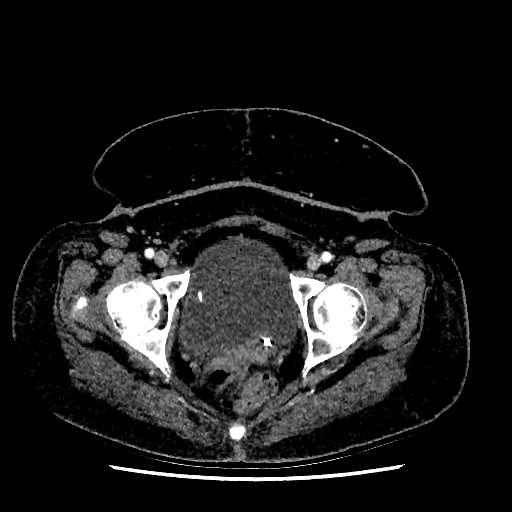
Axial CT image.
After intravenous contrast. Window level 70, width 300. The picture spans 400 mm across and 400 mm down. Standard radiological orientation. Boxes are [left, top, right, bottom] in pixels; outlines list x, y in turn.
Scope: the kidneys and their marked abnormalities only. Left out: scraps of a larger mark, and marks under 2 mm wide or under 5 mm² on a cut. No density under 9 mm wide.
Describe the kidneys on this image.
The slice lies below the level of the kidneys, by about 14 cm; no kidney tissue is cut.